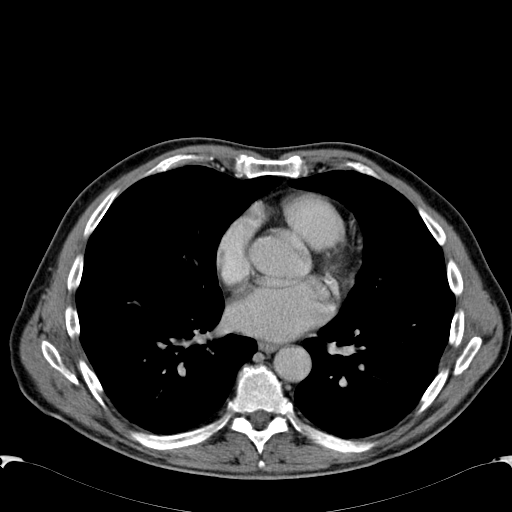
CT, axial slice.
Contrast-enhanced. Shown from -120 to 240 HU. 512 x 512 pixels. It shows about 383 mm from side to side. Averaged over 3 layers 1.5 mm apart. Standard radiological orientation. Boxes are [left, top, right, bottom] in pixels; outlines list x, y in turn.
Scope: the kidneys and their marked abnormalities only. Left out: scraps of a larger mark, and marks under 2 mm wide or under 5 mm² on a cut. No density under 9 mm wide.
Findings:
This slice is about 9 cm above the level of the kidneys and shows no kidney.